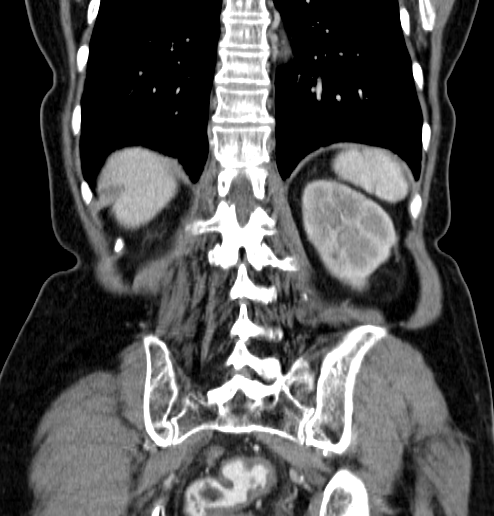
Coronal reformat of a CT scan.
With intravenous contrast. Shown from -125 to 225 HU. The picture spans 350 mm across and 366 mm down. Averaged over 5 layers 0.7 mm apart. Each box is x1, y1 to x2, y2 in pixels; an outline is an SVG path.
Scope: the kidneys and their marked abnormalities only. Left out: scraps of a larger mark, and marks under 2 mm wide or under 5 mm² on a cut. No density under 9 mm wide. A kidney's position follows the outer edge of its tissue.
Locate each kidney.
No right kidney on this image. Left kidney tissue: outline M312 180H333L340 184L346 185L349 188L361 193L365 197L372 199L386 212L393 224L395 243L391 250L390 256L383 264L375 270L374 273L368 279L365 286H350L346 282H343L335 277L323 263L309 237L305 227V217L303 213L302 198L305 186Z.
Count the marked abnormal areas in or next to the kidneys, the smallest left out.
None.
No focal abnormality is recorded in the left kidney on this cut.